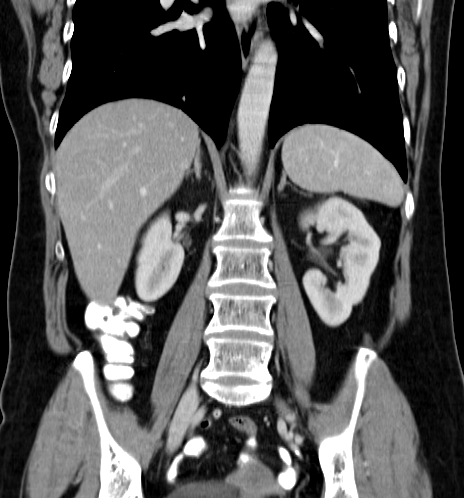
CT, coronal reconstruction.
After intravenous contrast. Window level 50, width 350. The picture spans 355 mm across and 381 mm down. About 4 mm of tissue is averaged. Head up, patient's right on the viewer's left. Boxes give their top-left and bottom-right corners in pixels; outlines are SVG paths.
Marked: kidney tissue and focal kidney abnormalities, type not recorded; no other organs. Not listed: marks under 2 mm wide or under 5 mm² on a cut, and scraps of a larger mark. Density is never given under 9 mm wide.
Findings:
Right kidney tissue: outline M163 216H167L171 224L172 240L178 241L183 247L184 260L182 268L176 280L165 295L154 302L146 303L138 295L136 288L138 257L144 243L145 235L150 227Z. Left kidney tissue: outline M331 197L342 198L357 208L362 213L367 222L371 225L381 241V246L379 248V259L376 268L371 276L366 294L363 299L352 309L349 317L337 327H331L325 324L323 320L320 318L313 307L303 284V277L310 269H317L325 276L326 286L332 291H334L336 289L337 284L342 283L346 277L342 253L349 243V238L347 235L345 233L329 234L324 232L314 223L307 227H303L302 225L304 216L314 213L321 204L326 202Z.
No focal abnormality is marked in either kidney on this image.